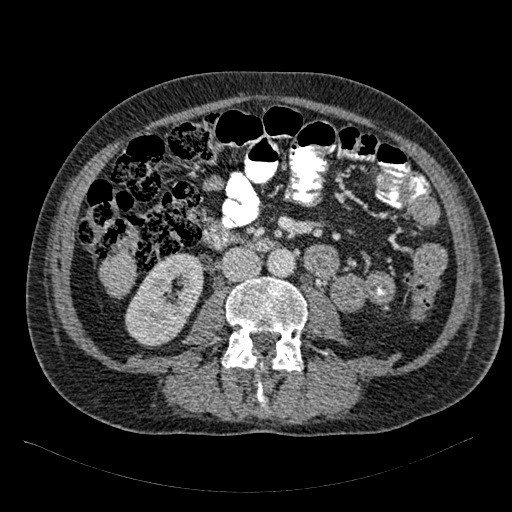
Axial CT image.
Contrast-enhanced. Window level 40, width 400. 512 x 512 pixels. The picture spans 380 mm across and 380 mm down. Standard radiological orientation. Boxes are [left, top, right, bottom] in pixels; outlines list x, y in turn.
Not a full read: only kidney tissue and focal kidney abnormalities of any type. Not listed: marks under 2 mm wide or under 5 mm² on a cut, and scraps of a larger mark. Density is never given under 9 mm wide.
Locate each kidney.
The right renal parenchyma is at [123, 252, 205, 347]. No left kidney on this image.
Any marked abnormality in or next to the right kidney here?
Yes. Right renal lesion, at [185, 315, 191, 321]; under 5 mm on this cut.
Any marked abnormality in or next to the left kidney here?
No.